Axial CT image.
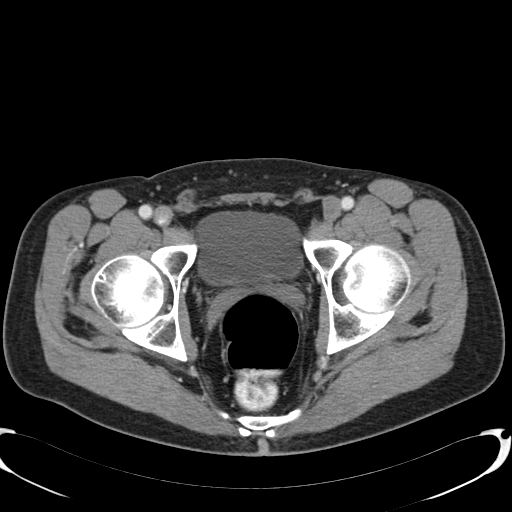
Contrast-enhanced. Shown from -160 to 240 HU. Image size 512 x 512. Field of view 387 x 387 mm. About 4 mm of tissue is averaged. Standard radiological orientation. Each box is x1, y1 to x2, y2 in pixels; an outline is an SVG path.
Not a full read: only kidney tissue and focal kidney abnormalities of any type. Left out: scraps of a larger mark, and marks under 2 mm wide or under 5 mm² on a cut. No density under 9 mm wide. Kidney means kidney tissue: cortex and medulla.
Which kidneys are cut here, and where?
No kidney is on this slice, which lies roughly 21 cm below the level of the kidney.
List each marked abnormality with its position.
None.